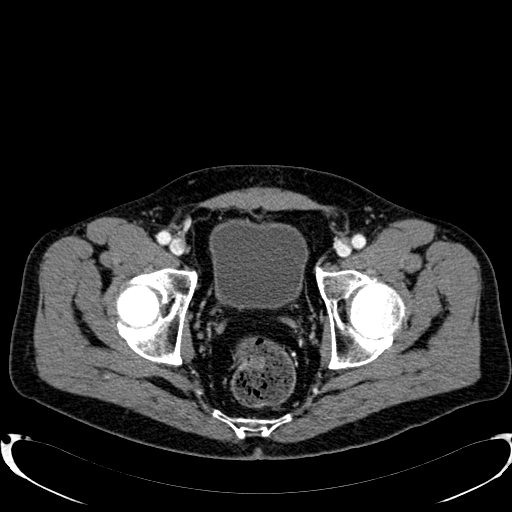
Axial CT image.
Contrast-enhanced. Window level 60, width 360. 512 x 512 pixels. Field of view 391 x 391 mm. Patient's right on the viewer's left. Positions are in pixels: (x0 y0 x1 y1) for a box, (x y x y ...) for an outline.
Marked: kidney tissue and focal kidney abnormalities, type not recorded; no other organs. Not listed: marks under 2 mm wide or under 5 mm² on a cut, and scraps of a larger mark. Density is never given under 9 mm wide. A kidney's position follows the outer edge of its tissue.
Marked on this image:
This slice is about 15 cm below the level of the kidney and shows no kidney.